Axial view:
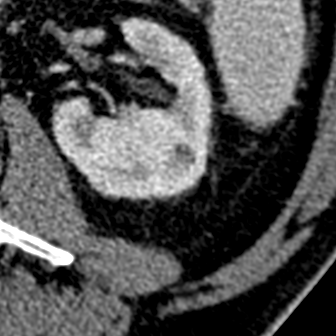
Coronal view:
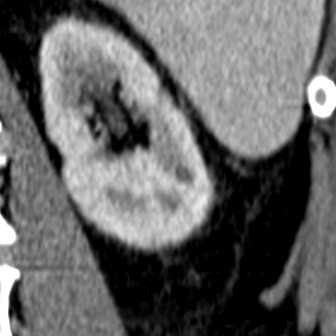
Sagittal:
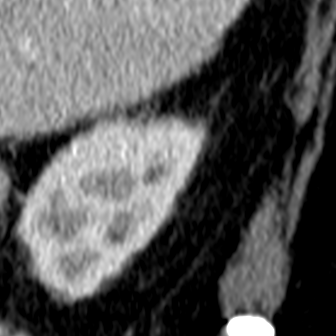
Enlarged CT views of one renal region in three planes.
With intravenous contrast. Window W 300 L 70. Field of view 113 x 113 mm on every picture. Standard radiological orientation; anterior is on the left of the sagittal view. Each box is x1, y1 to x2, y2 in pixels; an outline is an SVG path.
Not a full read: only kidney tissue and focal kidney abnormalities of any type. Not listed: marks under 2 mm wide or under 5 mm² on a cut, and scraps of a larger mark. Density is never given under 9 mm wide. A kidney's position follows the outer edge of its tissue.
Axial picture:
Left kidney tissue: x1=49 y1=15 x2=215 y2=202, cut through its middle third.
- 7 mm abnormality of the left kidney, posterolateral part, at x1=176 y1=144 x2=197 y2=165.
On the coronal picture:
Left kidney x1=37 y1=12 x2=217 y2=251.
- Abnormality of the left kidney, lateral part, 6 mm, at x1=176 y1=165 x2=196 y2=184.
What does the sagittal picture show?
Left kidney x1=15 y1=112 x2=211 y2=307.
- Abnormality of the left kidney, at x1=110 y1=229 x2=126 y2=245; smaller than 5 mm in this plane.
- 8 mm abnormality of the left kidney, posterior part, at x1=142 y1=165 x2=164 y2=187.
The abnormality at x1=176 y1=144 x2=197 y2=165 (axial), x1=176 y1=165 x2=196 y2=184 (coronal) and x1=142 y1=165 x2=164 y2=187 (sagittal) is one and the same: left kidney, posterolateral middle third, 6 mm wide, 6 mm deep and 6 mm tall on these cuts.